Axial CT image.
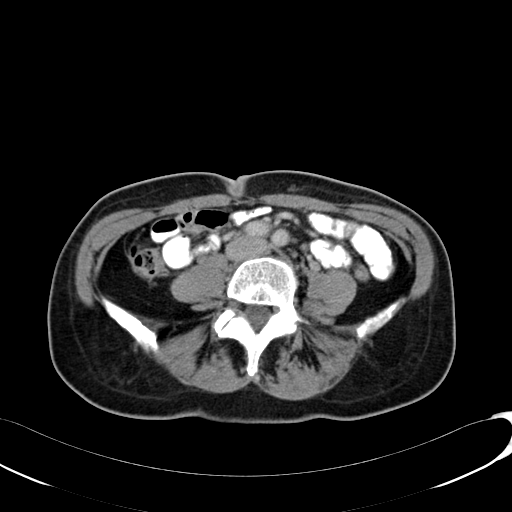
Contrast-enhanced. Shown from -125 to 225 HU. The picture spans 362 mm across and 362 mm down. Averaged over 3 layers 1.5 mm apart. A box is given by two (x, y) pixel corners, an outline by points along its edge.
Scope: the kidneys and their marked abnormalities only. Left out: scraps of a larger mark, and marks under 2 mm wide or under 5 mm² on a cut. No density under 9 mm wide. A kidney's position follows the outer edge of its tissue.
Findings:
This slice is roughly 4 cm below the level of the kidneys and shows no kidney.